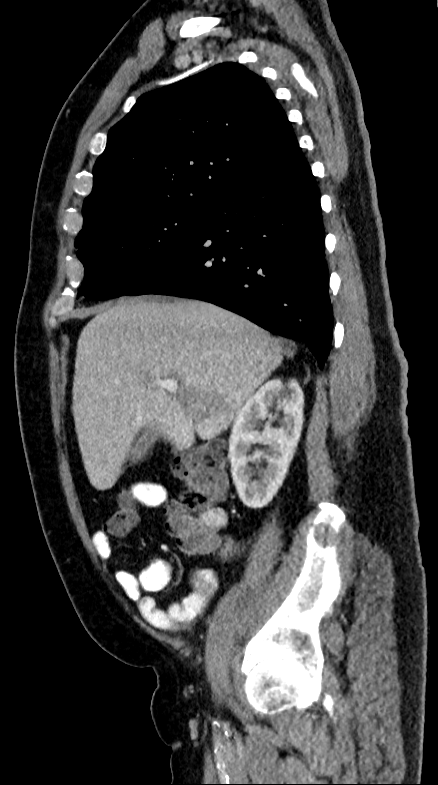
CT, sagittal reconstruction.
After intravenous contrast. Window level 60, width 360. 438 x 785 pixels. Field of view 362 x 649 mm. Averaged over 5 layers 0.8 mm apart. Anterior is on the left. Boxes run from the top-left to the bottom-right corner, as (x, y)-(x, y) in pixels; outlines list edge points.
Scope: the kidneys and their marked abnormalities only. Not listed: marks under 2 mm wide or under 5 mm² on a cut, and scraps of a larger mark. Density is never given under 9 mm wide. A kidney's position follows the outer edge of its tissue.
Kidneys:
Right kidney (227, 377)-(306, 511).
No lesion is recorded in the right kidney on this cut.